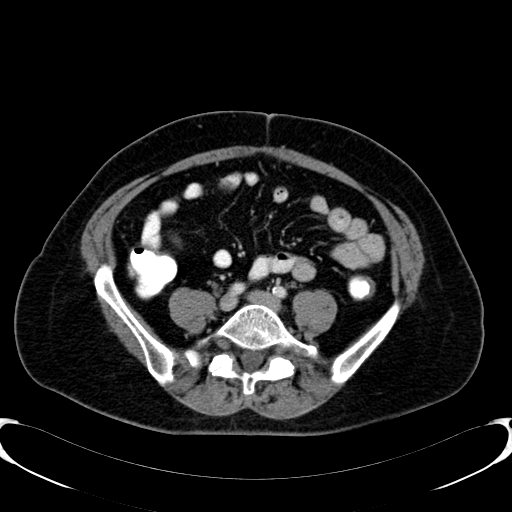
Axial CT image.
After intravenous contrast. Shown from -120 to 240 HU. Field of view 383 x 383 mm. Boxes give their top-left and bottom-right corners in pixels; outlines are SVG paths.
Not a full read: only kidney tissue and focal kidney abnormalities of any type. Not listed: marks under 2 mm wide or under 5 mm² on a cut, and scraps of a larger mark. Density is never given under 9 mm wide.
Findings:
No kidney is on this slice, which lies roughly 4 cm below the level of the kidneys.